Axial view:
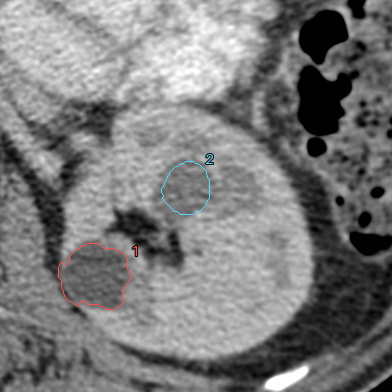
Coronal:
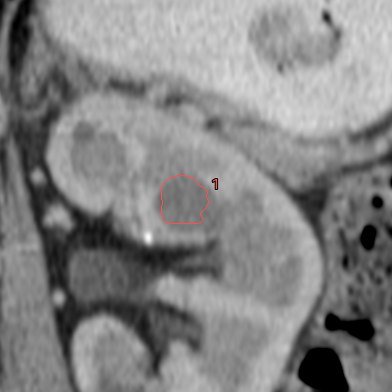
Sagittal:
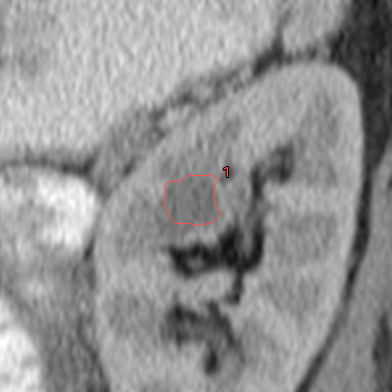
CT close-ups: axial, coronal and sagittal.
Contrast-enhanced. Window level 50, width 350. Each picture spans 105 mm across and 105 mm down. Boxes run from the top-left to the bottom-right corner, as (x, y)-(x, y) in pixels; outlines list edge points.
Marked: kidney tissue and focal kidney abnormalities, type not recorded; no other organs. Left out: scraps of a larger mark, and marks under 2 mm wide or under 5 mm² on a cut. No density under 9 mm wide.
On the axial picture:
Left kidney tissue: outline (136, 107) (169, 107) (173, 110) (183, 110) (220, 123) (228, 123) (231, 128) (247, 134) (274, 158) (298, 201) (306, 230) (314, 246) (314, 264) (311, 268) (311, 278) (306, 288) (306, 294) (295, 315) (276, 334) (236, 358) (216, 358) (212, 361) (196, 361) (193, 358) (166, 358) (150, 350) (143, 350) (135, 345) (127, 345) (109, 337) (93, 324) (90, 324) (77, 308) (80, 300) (86, 300) (89, 303) (99, 303) (107, 308) (114, 308) (121, 303) (121, 290) (129, 279) (126, 259) (120, 253) (114, 250) (104, 250) (98, 245) (88, 245) (78, 250) (71, 257) (71, 262) (63, 265) (63, 243) (65, 241) (65, 225) (68, 219) (65, 214) (68, 190) (89, 159) (110, 145) (116, 118) (121, 113), at the level of its mid portion.
1. The left kidney has an abnormality of 19 x 18 mm, medial part, mean about 10 HU, near water density.
2. 14 x 12 mm abnormality of the left kidney, anterior part, mean about 40 HU, darker than the nearby kidney tissue (about 85 HU).
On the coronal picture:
Left kidney (42, 88)-(327, 391) (partly outside the picture).
1. 14 x 13 mm abnormality of the left kidney, mid portion.
Marked but not outlined on the picture:
Left renal abnormality, outline (103, 379) (108, 379) (113, 383) (123, 386) (128, 389) (139, 386) (142, 387) (143, 391) (99, 391) (100, 384); partly outside the picture.
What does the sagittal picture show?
Left kidney (89, 58)-(366, 391) (partly outside the picture).
1. 16 x 15 mm abnormality of the left kidney, anterior mid portion.
The abnormality at (161, 161)-(210, 215) (axial), (161, 175)-(209, 224) (coronal) and (163, 175)-(221, 226) (sagittal) is one and the same: left kidney, anterior mid portion, transverse 12 mm, AP 14 mm, craniocaudal 13 mm.